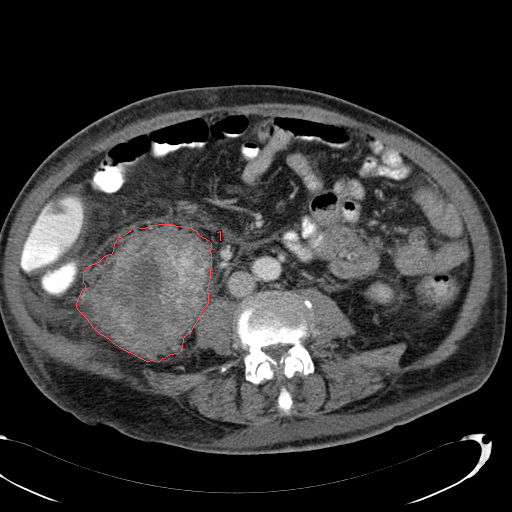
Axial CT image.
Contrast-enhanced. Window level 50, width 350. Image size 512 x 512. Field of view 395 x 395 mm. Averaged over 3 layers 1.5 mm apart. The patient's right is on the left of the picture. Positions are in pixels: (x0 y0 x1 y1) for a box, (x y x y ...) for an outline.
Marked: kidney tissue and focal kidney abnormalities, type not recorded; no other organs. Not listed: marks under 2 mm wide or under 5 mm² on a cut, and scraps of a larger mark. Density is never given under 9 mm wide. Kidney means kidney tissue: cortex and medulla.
No right kidney tissue is outlined on this cut, only the focal lesion. Left kidney tissue: (366 281 396 305); the slice crosses its lower pole.
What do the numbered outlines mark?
1. Focal lesion of the right kidney, 11.3 x 10.0 cm, average density 45 HU.